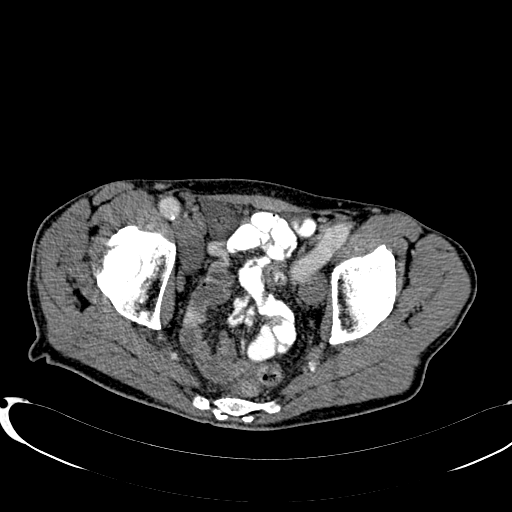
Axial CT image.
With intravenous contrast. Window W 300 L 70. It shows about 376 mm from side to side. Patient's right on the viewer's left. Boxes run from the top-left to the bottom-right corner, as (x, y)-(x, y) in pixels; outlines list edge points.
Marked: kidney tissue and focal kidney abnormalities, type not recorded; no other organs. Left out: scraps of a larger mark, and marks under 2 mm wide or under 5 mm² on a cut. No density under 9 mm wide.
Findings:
The slice lies below the level of the kidneys, by roughly 16 cm; no kidney tissue is cut.